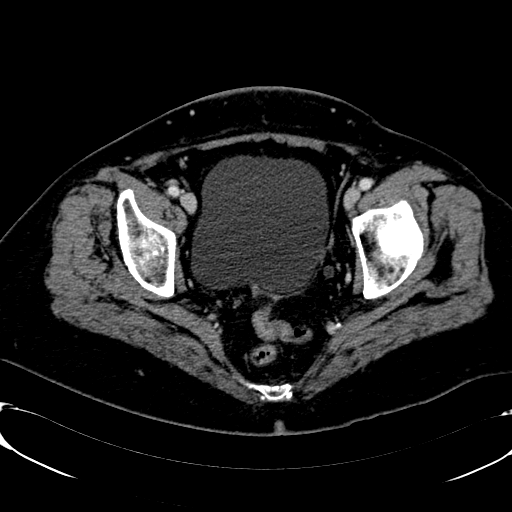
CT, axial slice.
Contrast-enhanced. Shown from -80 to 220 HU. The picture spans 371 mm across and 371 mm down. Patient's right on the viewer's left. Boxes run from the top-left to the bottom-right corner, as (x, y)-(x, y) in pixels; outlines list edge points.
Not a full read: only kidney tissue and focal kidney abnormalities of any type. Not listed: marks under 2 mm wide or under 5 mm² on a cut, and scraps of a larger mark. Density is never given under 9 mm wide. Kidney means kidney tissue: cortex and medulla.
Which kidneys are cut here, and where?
No kidney is on this slice, which lies roughly 13 cm below the level of the kidneys.
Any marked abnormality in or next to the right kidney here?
No.
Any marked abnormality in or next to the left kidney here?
No.